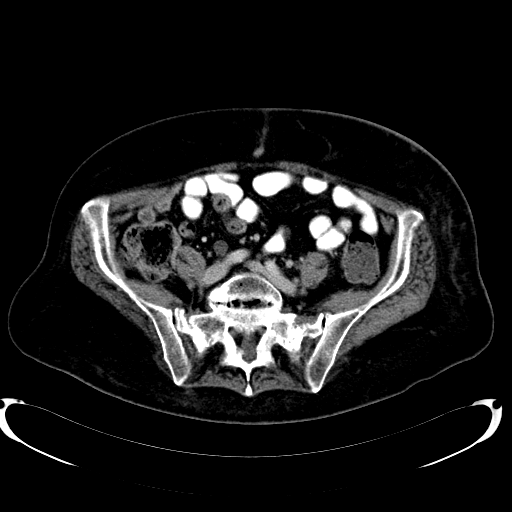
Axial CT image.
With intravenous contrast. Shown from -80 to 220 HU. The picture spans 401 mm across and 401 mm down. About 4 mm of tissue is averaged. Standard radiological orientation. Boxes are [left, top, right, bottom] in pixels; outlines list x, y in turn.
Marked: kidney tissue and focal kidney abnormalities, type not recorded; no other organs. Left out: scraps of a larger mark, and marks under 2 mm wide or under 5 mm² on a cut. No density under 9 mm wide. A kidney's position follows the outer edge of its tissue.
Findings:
This slice is roughly 4 cm below the level of the kidneys and shows no kidney.